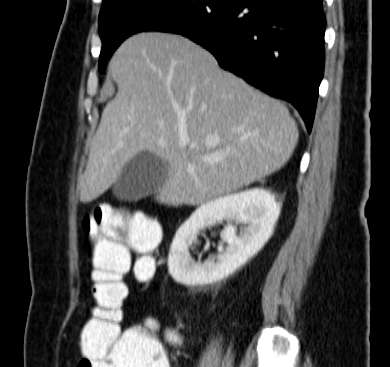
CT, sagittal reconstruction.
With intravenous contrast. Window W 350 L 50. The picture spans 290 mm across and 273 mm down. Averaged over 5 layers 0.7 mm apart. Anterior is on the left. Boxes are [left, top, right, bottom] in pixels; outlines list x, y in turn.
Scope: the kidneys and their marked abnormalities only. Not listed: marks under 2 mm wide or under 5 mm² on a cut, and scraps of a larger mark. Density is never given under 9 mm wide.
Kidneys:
Right kidney tissue: [166, 186, 282, 290].
Focal abnormality of the right kidney, posterior part, 10 x 8 mm, at [274, 191, 287, 204].